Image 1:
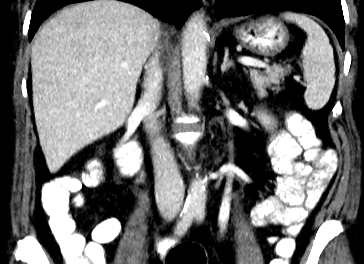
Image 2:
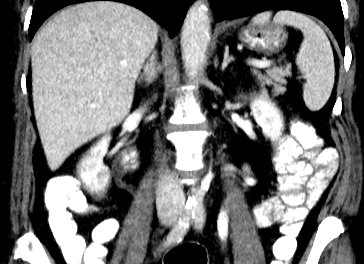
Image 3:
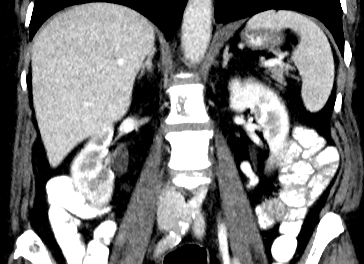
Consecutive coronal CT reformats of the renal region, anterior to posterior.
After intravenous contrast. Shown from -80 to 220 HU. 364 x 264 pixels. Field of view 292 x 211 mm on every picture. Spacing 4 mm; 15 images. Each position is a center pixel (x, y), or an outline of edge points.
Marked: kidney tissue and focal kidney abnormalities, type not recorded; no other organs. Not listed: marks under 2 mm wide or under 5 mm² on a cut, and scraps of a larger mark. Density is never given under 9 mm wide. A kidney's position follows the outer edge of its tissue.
The left kidney comes into view on image 1. Right kidney: first seen on image 2. On image 1, left kidney center (266, 122). Images 1 to 3: no focal abnormality recorded.
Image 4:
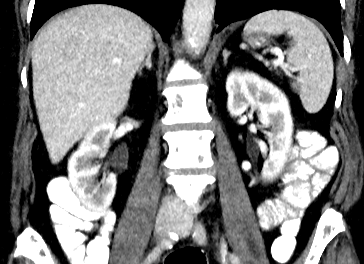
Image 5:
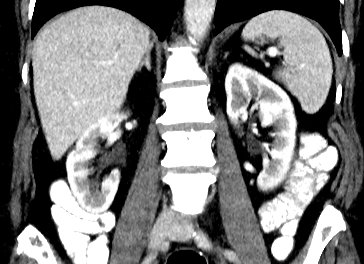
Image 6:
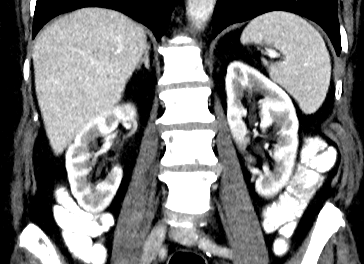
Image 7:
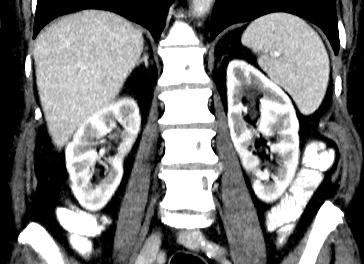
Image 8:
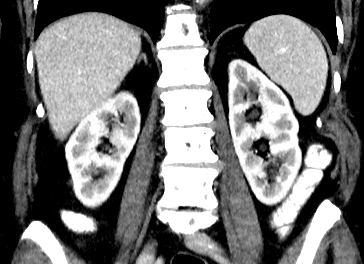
On image 6, right kidney center (101, 159) and left kidney center (262, 129). Focal abnormality of the right kidney, anterolateral mid portion, 5 x 4 mm, seen on image 5, center (72, 149). 7 x 5 mm focal abnormality of the right kidney, lateral lower pole, on images 7 to 8, widest on image 7 at center (71, 183).
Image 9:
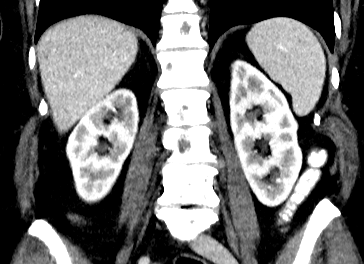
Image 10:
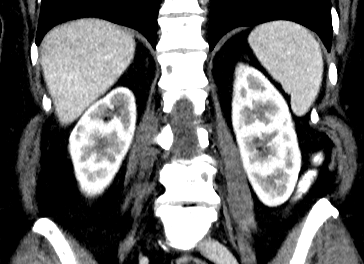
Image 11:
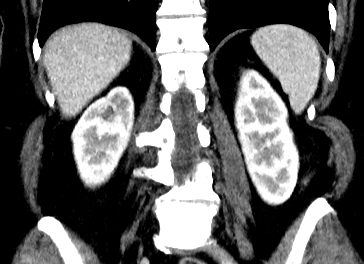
Image 10: right kidney center (103, 141) and left kidney center (266, 135).
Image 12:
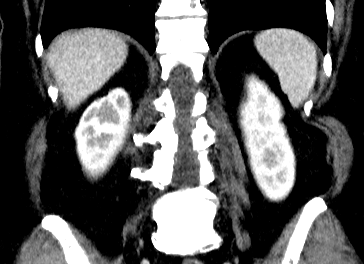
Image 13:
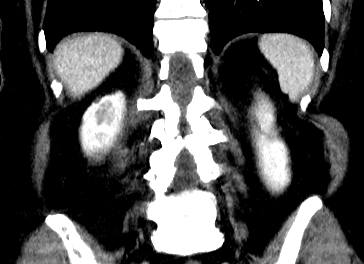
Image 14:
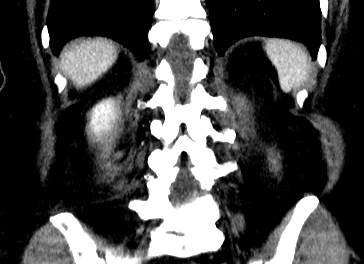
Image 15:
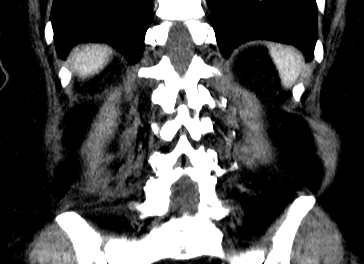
8 x 5 mm focal abnormality of the right kidney, posterolateral upper pole, seen on image 13, center (97, 100). Left kidney: last seen on image 13. Right kidney: last seen on image 14.
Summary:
The right kidney measures about 11 cm from pole to pole (tissue volume about 110 mL), with three marked focal abnormalities seen on these images.
The left kidney measures about 12.5 cm from pole to pole (tissue volume about 140 mL), with no marked focal abnormalities.